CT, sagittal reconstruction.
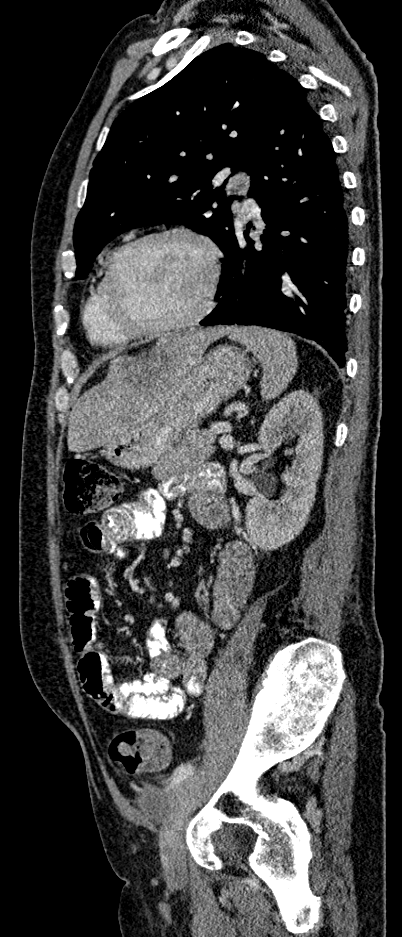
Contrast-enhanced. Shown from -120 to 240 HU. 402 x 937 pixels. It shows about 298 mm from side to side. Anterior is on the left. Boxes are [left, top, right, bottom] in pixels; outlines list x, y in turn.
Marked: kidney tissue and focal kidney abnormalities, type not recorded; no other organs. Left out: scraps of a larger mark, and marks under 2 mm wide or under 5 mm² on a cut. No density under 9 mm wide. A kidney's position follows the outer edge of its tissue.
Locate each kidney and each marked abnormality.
Left kidney [244, 388, 325, 551].
No abnormality is recorded in the left kidney on this cut.